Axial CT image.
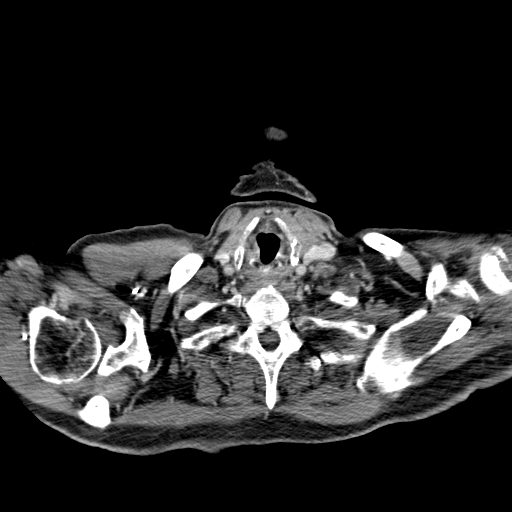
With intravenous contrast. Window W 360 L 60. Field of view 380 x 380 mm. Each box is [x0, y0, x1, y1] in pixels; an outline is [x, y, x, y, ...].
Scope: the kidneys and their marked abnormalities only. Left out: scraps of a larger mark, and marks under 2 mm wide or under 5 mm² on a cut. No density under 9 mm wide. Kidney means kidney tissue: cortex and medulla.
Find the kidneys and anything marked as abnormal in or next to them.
This slice is about 27 cm above the level of the kidney and shows no kidney.